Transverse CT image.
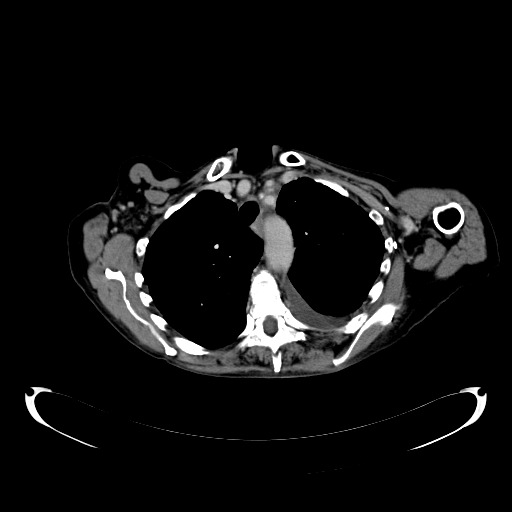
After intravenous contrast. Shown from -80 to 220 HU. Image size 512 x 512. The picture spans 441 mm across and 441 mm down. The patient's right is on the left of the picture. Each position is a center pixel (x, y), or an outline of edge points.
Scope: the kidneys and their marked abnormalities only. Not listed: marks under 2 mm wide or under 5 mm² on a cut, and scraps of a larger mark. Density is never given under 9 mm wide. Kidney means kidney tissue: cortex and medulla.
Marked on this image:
No kidney is on this slice, which lies roughly 17 cm above the level of the kidneys.